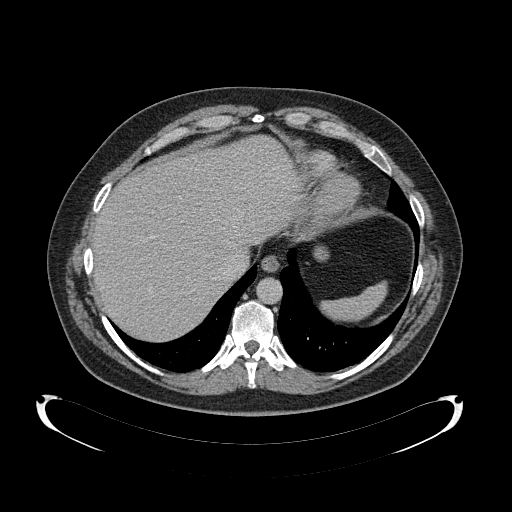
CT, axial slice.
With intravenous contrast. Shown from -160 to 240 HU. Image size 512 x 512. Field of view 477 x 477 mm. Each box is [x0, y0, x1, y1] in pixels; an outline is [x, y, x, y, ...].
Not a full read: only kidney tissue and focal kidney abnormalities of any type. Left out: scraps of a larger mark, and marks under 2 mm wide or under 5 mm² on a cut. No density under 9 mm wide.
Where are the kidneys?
This slice is roughly 6 cm above the level of the kidneys and shows no kidney.
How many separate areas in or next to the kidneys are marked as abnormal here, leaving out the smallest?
None.